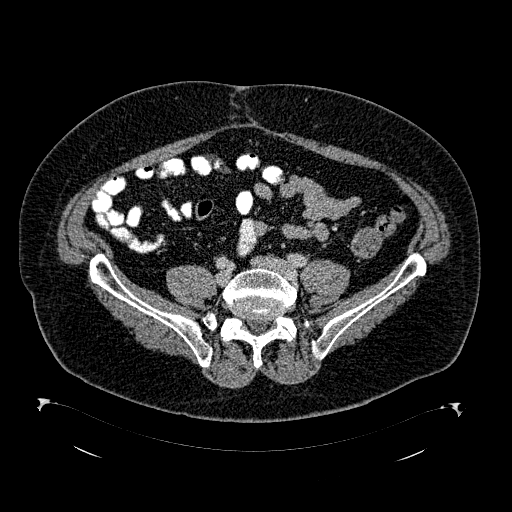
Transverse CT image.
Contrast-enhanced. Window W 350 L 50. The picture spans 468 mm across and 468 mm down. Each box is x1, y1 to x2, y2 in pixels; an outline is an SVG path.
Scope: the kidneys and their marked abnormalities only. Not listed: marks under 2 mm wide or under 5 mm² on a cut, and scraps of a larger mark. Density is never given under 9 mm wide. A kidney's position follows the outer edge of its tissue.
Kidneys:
This slice is about 8 cm below the level of the kidneys and shows no kidney.